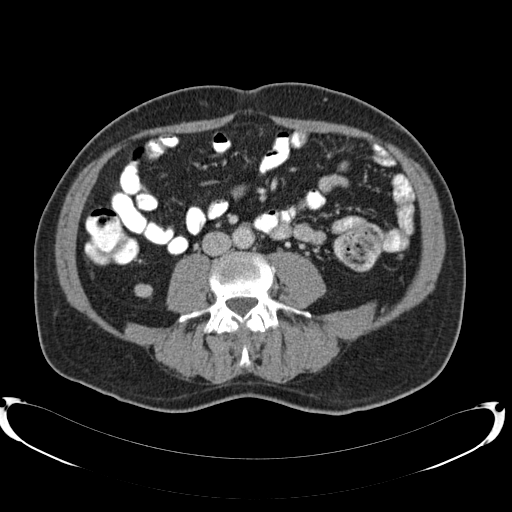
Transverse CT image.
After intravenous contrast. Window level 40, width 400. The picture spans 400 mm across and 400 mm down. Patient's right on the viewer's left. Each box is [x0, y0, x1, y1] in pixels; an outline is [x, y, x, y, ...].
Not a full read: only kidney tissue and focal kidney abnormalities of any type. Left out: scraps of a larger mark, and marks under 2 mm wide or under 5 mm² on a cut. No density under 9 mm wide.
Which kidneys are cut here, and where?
The slice lies below the level of the kidneys, by less than 3 cm; no kidney tissue is cut.
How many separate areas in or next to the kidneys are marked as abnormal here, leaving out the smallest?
None.